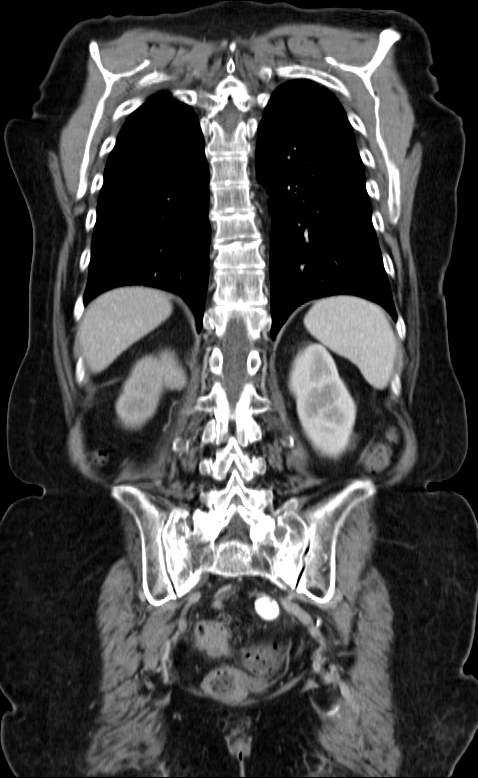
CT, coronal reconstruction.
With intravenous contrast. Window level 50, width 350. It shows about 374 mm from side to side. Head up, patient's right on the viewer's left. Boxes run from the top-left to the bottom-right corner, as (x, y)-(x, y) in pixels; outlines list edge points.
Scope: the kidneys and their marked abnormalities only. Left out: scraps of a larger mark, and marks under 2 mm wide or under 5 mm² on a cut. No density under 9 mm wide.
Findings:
The right renal parenchyma is at (116, 350)-(189, 429). Left kidney (288, 341)-(358, 458).
No focal abnormality is recorded in either kidney on this cut.